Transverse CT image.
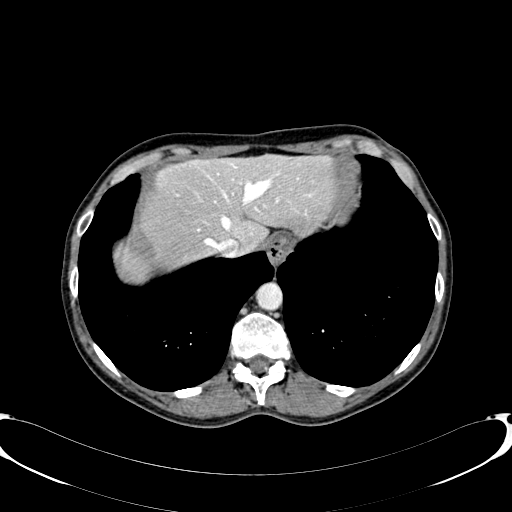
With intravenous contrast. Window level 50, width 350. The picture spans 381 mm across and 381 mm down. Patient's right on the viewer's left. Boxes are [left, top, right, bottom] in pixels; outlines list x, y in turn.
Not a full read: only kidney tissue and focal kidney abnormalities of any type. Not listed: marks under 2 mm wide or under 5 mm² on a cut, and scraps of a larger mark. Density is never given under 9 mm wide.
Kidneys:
This slice is roughly 3 cm above the level of the kidneys and shows no kidney.